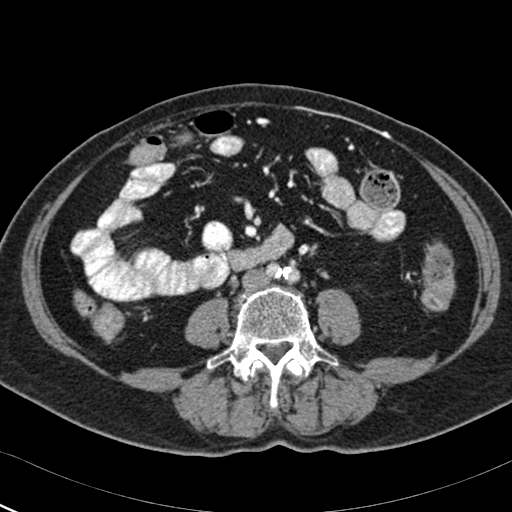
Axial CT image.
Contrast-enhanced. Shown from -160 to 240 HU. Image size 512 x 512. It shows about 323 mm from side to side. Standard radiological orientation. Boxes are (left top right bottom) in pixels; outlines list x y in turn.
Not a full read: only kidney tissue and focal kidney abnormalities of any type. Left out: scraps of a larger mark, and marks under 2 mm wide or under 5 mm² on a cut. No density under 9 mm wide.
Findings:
The slice lies below the level of the kidneys, by less than 3 cm; no kidney tissue is cut.